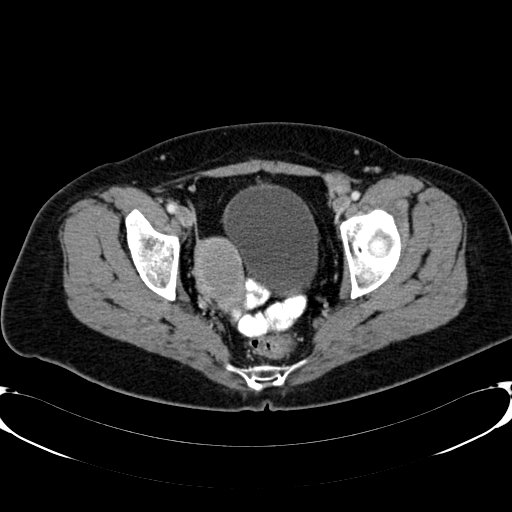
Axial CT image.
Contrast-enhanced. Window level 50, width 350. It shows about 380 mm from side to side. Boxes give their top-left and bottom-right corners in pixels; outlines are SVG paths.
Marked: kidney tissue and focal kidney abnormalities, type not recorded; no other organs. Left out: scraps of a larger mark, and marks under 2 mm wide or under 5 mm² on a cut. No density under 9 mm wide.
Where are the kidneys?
No kidney is on this slice, which lies about 12 cm below the level of the kidney.
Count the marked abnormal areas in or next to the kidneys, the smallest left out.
None.